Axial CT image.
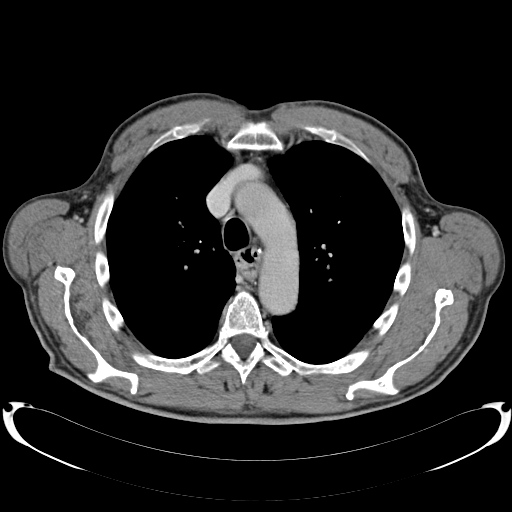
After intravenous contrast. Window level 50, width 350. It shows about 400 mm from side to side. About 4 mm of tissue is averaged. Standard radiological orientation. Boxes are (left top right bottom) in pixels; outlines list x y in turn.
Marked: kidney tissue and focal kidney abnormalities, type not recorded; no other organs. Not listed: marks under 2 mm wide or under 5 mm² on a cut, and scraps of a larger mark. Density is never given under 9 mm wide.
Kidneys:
This slice is about 14 cm above the level of the kidneys and shows no kidney.